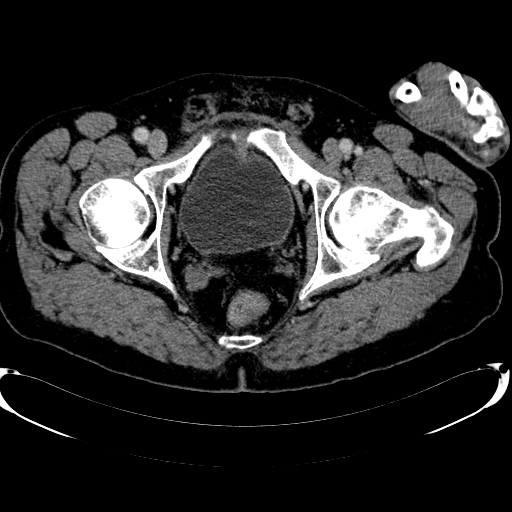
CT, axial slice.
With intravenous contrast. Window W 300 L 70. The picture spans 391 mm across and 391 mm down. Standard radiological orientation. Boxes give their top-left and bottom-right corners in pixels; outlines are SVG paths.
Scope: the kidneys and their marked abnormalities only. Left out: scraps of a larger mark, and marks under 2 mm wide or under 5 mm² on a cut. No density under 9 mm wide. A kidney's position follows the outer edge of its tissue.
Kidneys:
The slice lies below the level of the kidneys, by roughly 17 cm; no kidney tissue is cut.